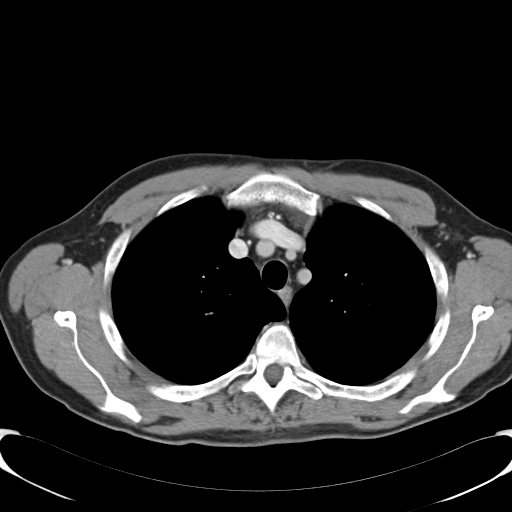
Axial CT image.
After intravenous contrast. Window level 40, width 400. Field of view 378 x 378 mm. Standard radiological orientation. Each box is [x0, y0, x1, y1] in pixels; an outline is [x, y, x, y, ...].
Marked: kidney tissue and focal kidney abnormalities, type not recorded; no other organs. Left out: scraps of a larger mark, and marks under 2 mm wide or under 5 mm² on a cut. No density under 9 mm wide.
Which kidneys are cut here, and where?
No kidney is on this slice, which lies roughly 23 cm above the level of the kidney.
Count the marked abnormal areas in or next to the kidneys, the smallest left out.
None.